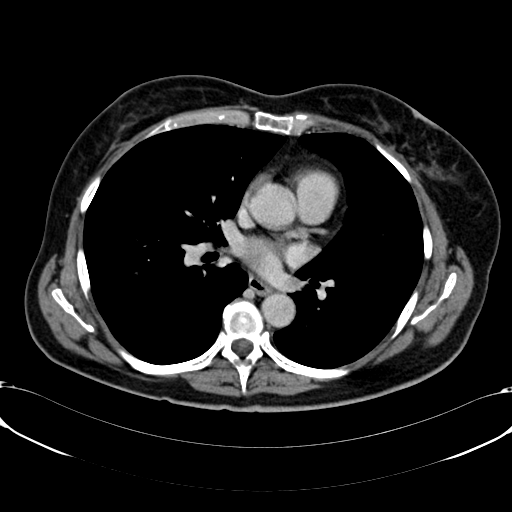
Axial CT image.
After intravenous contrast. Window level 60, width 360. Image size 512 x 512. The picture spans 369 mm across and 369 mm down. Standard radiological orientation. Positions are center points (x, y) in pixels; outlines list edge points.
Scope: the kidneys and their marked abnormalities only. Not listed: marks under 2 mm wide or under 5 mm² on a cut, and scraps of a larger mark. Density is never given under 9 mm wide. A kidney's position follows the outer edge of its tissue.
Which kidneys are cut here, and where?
The slice lies above the level of the kidneys, by roughly 12 cm; no kidney tissue is cut.
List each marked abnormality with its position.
None.